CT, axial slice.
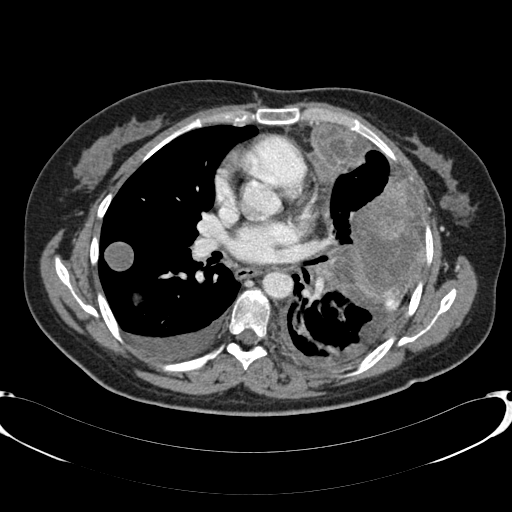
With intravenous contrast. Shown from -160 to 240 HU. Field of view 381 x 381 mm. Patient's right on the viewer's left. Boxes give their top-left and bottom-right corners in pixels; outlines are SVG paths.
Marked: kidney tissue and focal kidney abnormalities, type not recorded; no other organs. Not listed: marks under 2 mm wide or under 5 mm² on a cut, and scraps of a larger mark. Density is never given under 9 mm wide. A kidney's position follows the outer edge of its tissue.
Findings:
No kidney is on this slice, which lies about 11 cm above the level of the kidneys.